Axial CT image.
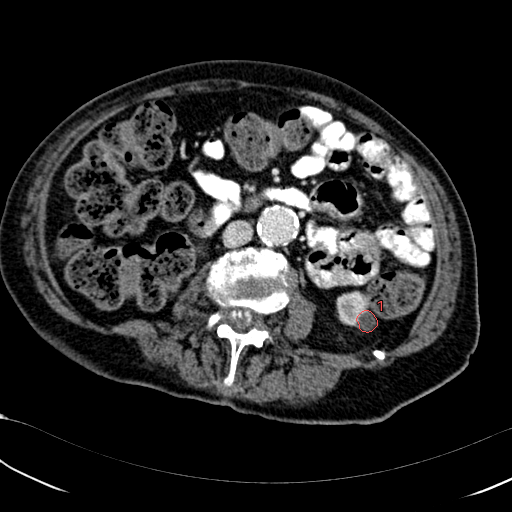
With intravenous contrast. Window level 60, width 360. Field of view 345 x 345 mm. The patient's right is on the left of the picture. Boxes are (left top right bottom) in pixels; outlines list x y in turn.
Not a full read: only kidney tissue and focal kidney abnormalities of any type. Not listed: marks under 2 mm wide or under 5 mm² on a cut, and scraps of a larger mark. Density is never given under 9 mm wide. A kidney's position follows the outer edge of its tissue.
The right kidney is not seen on this cut. The left renal parenchyma is at (334 290 369 330), at the level of its lower third.
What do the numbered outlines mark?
1. The left kidney has a focal abnormality of 13 x 12 mm, posterolateral part, attenuation near 10 HU, near water density, hypodense to the adjacent parenchyma (130 HU).